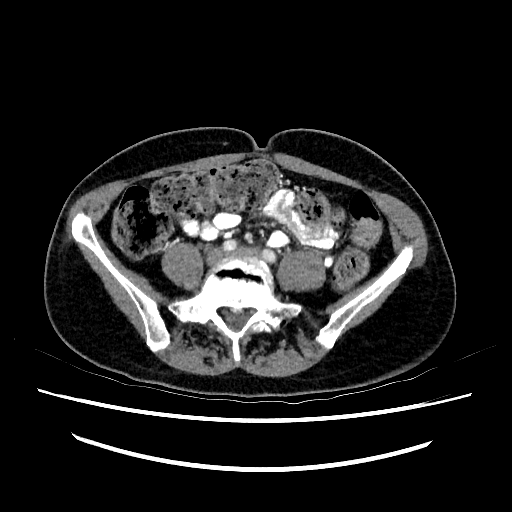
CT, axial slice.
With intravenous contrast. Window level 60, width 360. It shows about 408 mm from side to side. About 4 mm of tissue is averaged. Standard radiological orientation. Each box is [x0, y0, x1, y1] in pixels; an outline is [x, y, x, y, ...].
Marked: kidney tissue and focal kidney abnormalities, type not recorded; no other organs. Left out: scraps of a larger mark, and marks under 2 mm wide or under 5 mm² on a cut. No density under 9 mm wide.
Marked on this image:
This slice is roughly 5 cm below the level of the kidneys and shows no kidney.